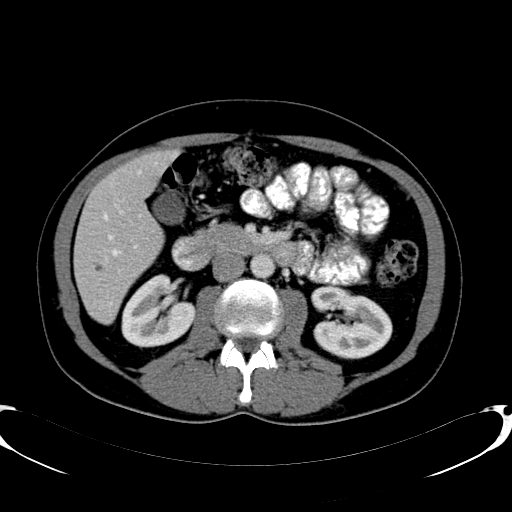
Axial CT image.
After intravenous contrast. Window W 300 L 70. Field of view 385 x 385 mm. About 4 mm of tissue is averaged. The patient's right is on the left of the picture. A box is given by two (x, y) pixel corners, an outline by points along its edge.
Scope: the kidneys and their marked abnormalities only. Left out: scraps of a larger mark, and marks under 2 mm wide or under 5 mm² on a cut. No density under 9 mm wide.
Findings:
Right kidney tissue: (120, 273)-(197, 349), at the level of its middle third. Left kidney (310, 284)-(394, 360); the slice crosses its middle third.
No focal abnormality is marked in either kidney on this image.